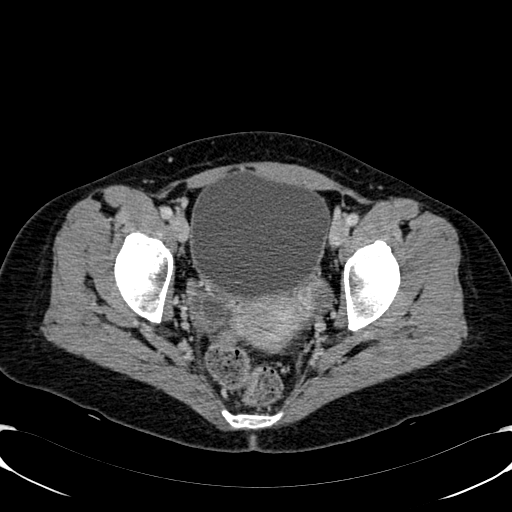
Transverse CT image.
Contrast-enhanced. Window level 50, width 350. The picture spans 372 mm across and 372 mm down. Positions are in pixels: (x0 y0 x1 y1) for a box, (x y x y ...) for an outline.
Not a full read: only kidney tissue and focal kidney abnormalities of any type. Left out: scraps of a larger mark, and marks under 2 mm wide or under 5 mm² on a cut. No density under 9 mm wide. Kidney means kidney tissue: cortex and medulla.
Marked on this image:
The slice lies below the level of the kidneys, by about 13 cm; no kidney tissue is cut.